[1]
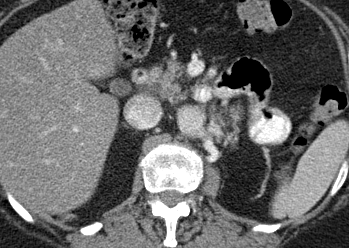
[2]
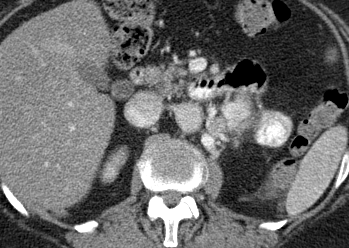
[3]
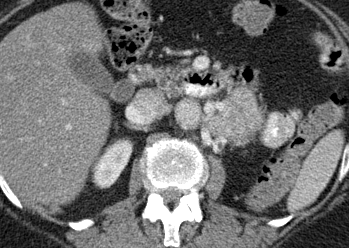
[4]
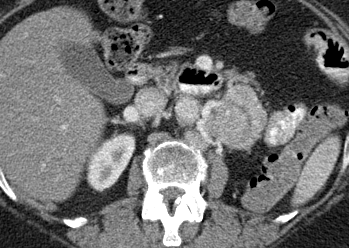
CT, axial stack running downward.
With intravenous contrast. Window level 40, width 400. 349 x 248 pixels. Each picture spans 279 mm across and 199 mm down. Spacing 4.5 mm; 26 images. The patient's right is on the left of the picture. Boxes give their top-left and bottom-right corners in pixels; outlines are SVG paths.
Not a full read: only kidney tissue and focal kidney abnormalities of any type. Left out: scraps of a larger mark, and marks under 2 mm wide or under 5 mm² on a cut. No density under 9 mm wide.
Right kidney: first seen on image 2. Image 4: right kidney x1=87 y1=134 x2=136 y2=190. Images 1 to 4: no focal abnormality recorded.
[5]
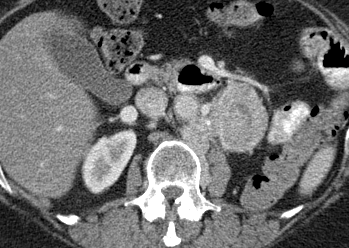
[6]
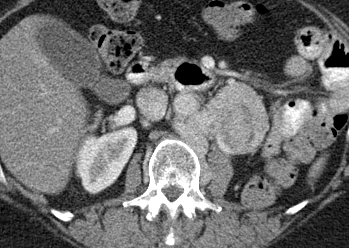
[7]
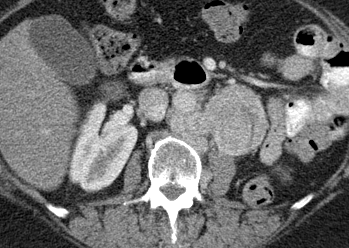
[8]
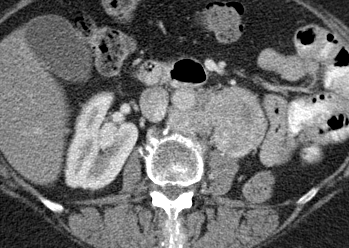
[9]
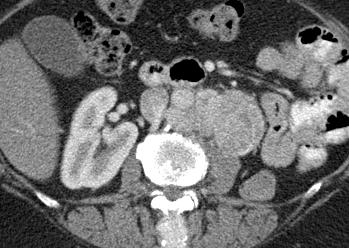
On image 7, right kidney x1=69 y1=99 x2=139 y2=193.
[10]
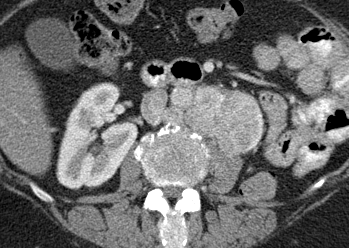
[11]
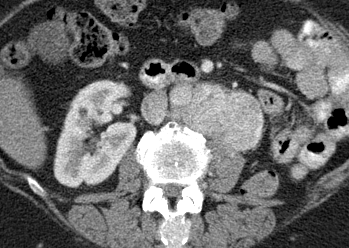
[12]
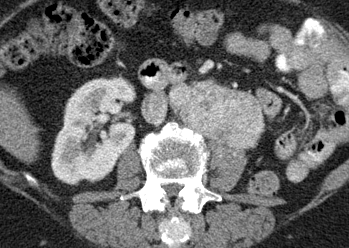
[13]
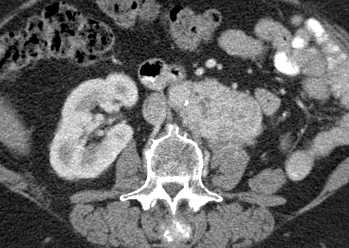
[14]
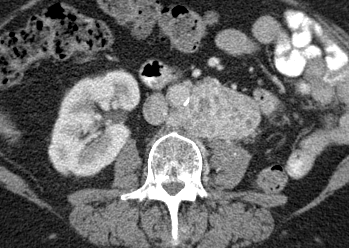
Focal abnormality of the right kidney, 9 mm, on images 10 to 11, widest on image 11 at x1=78 y1=105 x2=89 y2=118.
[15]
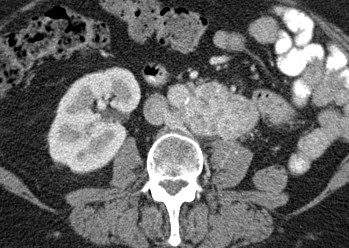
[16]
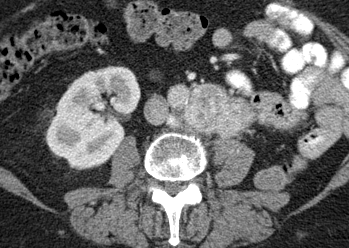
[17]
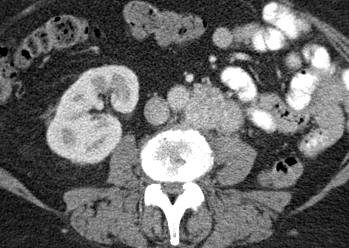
Image 15: right kidney x1=47 y1=68 x2=141 y2=172. Images 15 to 17: no focal abnormality recorded.
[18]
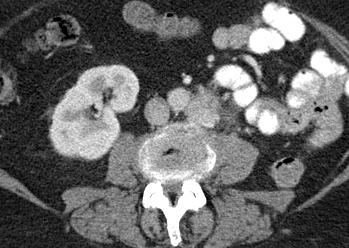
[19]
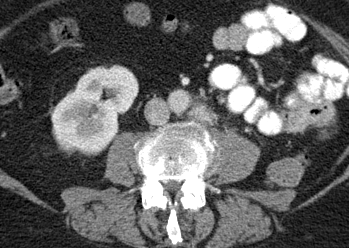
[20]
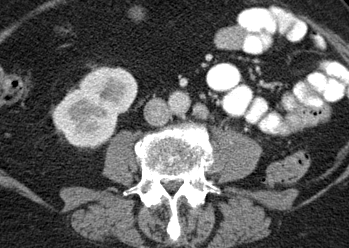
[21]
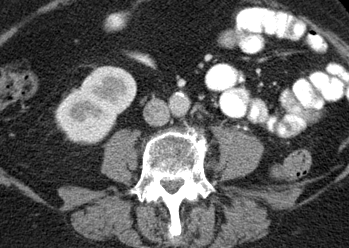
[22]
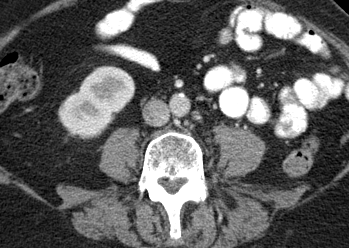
On image 20, right kidney x1=51 y1=65 x2=139 y2=146. No focal abnormality is marked on images 18 to 22.
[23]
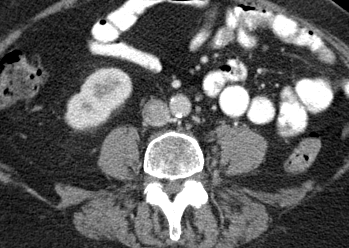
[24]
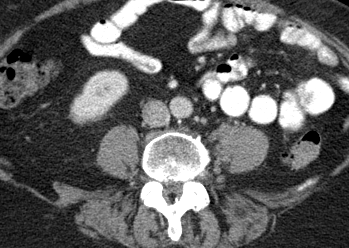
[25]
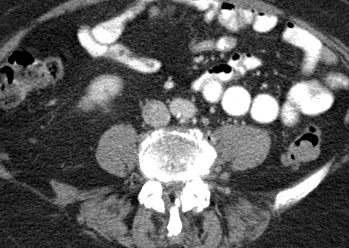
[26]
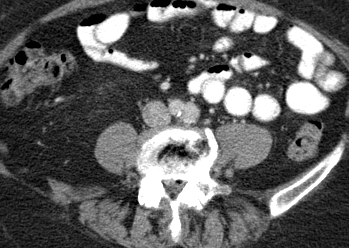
Image 23: right kidney x1=65 y1=66 x2=133 y2=130. No focal abnormality is marked on images 23 to 26. The right kidney ends on image 25.
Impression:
Right kidney: about 250 mL of kidney tissue, one marked focal abnormality.
The left renal fossa holds no kidney.